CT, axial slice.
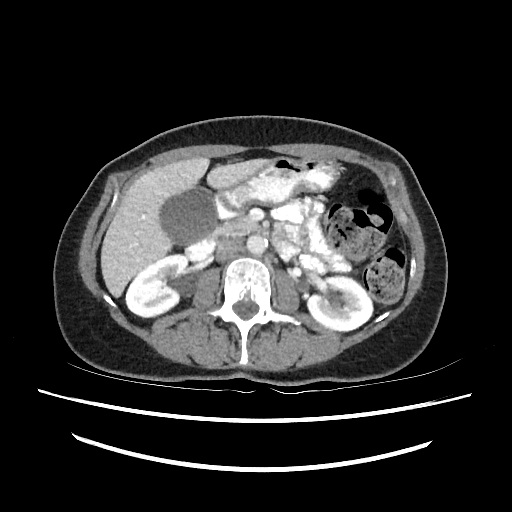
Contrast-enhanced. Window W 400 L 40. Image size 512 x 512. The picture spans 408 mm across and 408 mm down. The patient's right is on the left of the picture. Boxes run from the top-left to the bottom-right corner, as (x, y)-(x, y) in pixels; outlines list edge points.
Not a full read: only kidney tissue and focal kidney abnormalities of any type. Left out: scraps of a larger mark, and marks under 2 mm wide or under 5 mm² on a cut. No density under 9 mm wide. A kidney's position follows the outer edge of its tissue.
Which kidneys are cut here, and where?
The right renal parenchyma is at (124, 253)-(191, 320). Left kidney (306, 275)-(375, 333).
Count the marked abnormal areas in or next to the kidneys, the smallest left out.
None.
No abnormality is recorded in either kidney on this cut.